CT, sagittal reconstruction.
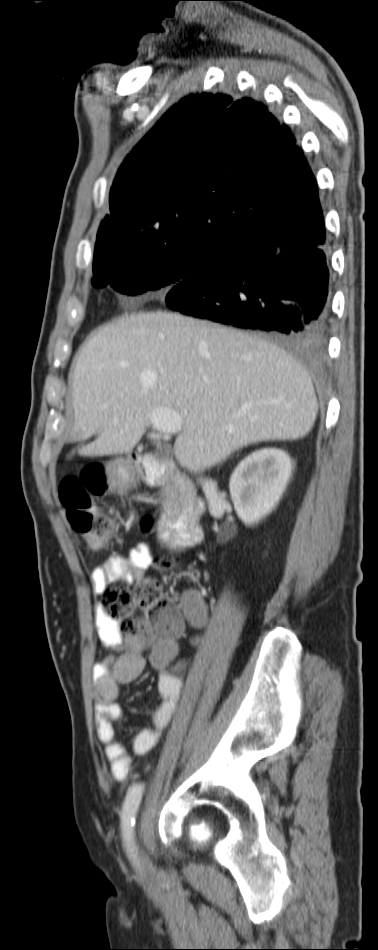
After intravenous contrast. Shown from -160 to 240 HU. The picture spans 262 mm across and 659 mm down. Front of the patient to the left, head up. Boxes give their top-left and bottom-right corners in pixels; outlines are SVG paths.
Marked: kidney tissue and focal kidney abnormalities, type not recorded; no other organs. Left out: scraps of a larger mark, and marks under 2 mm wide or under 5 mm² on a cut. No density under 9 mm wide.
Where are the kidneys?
The right renal parenchyma is at x1=228 y1=446 x2=292 y2=524.
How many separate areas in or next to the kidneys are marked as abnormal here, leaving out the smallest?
None.
No focal abnormality is recorded in the right kidney on this cut.